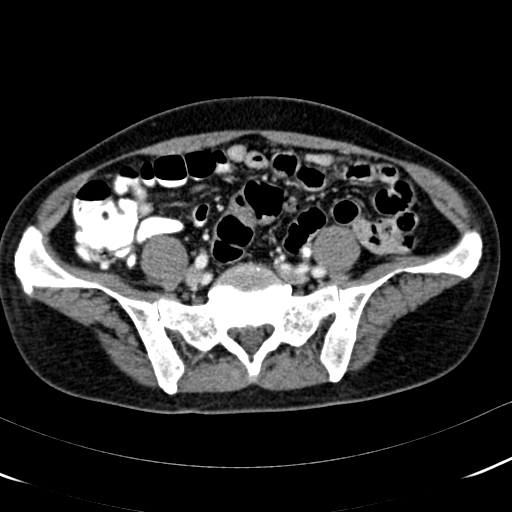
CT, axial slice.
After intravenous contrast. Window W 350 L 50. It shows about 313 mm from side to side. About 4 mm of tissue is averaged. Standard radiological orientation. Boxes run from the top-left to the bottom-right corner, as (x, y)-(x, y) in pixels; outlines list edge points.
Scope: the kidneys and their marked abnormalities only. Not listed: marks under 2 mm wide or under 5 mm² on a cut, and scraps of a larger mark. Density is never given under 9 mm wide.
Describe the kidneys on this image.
No kidney is on this slice, which lies roughly 7 cm below the level of the kidneys.